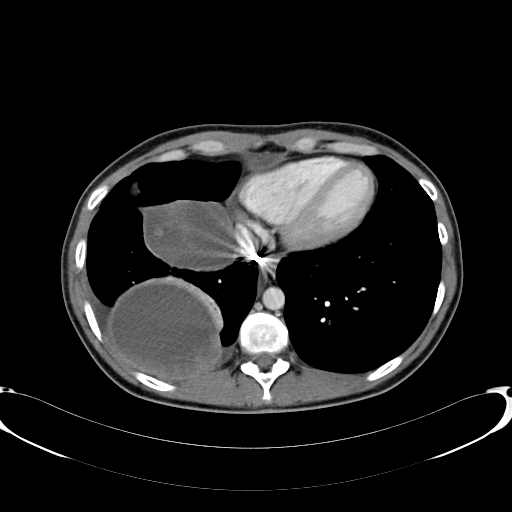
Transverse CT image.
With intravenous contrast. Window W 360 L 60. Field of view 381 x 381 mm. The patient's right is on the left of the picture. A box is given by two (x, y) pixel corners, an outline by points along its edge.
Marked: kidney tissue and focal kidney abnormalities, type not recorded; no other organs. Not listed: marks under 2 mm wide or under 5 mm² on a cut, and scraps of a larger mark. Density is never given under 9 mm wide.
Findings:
No kidney is on this slice, which lies about 5 cm above the level of the kidneys.